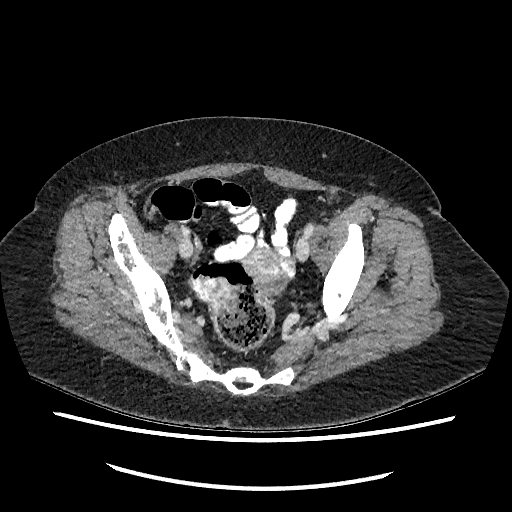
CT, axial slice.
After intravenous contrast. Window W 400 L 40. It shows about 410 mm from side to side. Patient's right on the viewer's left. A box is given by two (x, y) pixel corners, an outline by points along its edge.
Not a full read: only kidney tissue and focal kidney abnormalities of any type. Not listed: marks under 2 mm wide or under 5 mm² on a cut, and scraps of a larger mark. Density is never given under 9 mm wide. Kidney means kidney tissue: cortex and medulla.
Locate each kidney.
No kidney is on this slice, which lies about 8 cm below the level of the kidneys.
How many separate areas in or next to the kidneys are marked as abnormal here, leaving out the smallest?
None.